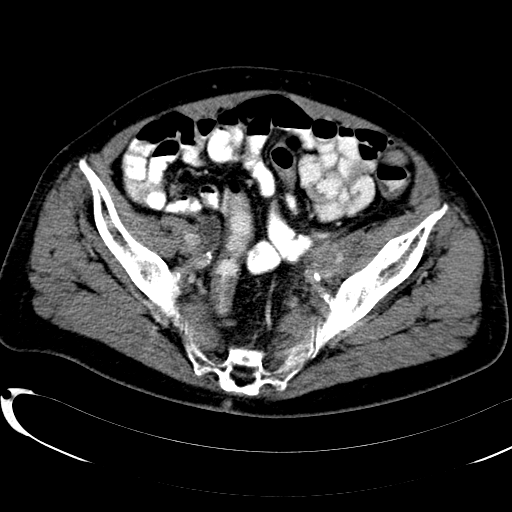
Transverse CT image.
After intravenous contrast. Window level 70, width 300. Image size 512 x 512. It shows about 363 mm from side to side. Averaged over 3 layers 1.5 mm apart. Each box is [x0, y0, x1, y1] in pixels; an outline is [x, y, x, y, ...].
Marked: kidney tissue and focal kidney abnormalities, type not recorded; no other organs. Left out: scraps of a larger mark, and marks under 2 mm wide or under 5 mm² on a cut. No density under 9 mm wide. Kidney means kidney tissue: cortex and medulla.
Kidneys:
The slice lies below the level of the kidneys, by about 7 cm; no kidney tissue is cut.